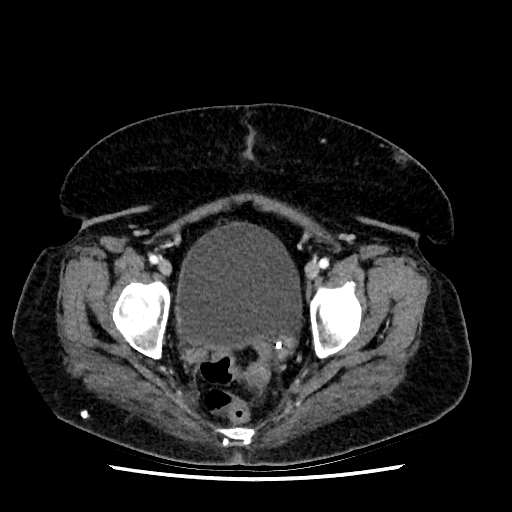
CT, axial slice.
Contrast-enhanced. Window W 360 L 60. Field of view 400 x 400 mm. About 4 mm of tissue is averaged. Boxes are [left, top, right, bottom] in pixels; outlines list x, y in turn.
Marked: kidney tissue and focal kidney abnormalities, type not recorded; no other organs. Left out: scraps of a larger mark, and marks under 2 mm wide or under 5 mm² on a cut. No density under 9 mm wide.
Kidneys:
No kidney is on this slice, which lies about 12 cm below the level of the kidneys.